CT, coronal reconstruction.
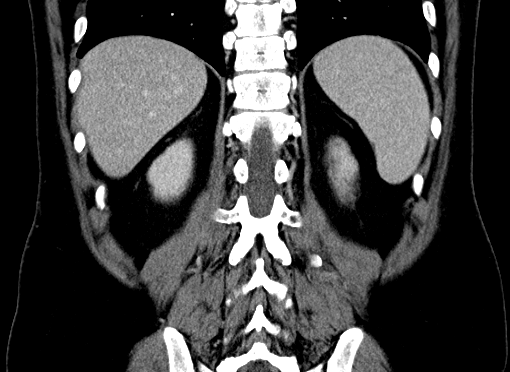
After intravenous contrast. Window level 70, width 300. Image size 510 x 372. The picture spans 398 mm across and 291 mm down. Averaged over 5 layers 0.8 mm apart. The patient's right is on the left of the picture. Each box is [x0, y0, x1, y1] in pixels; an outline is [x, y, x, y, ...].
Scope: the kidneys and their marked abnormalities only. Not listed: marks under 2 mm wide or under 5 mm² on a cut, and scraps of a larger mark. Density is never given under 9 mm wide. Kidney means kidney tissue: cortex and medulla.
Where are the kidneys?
Right kidney [146, 139, 196, 203]. The left renal parenchyma is at [326, 136, 360, 199].
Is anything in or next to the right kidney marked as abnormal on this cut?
No. No focal lesion is recorded in the right kidney on this cut.
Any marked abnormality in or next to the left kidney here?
No. No focal lesion is recorded in the left kidney on this cut.